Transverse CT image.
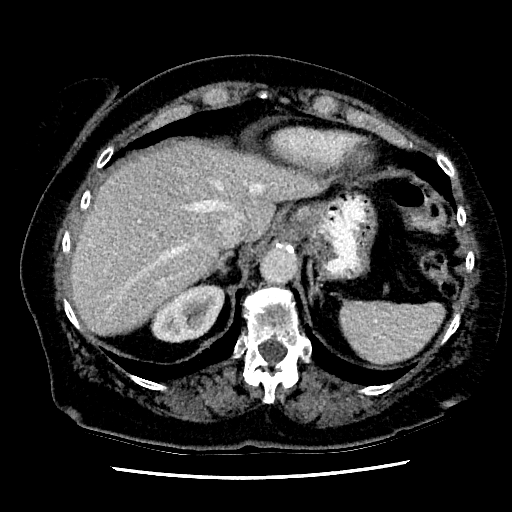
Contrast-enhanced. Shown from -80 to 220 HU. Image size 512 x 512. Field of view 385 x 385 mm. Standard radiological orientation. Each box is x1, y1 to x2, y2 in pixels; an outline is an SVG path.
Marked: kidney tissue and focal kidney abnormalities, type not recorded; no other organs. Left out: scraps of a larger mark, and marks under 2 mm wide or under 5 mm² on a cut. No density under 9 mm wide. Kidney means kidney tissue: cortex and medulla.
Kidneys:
Right kidney tissue: outline M202 285H216L224 290L225 293L224 303L217 318L209 330L198 338L183 340L180 342H167L157 337L153 331V322L158 312L179 294L194 287Z; the slice crosses its upper third. No left kidney on this image.
No focal abnormality is marked in the right kidney on this image.